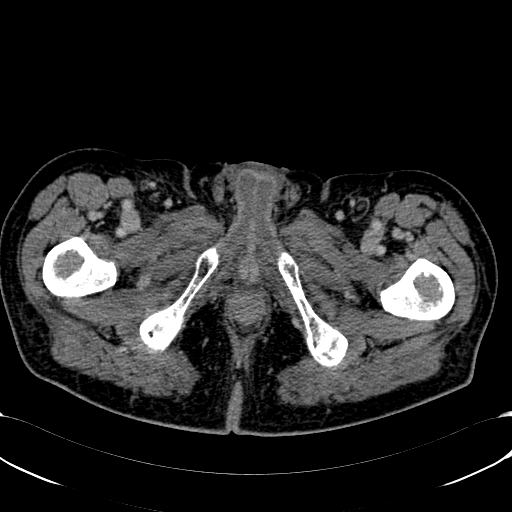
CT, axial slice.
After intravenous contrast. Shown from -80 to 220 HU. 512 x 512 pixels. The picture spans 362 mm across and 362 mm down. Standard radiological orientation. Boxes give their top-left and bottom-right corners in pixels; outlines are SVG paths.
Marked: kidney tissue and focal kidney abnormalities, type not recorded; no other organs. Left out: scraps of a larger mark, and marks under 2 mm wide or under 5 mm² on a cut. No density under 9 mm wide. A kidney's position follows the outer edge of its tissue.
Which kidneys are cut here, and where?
The slice lies below the level of the kidneys, by about 22 cm; no kidney tissue is cut.
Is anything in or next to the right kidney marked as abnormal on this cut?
No.
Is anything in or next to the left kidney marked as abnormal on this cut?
No.